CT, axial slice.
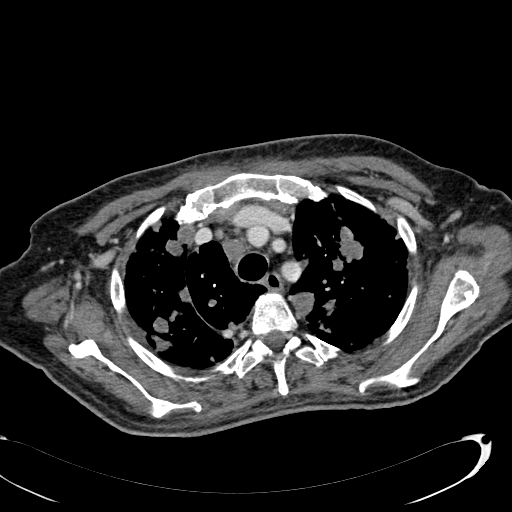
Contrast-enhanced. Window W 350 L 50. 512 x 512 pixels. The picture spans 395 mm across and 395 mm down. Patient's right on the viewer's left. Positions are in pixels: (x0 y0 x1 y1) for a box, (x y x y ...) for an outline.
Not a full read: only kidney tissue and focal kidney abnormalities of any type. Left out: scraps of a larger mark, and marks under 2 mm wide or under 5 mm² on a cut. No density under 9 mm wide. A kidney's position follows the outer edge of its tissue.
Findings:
No kidney is on this slice, which lies roughly 21 cm above the level of the kidneys.